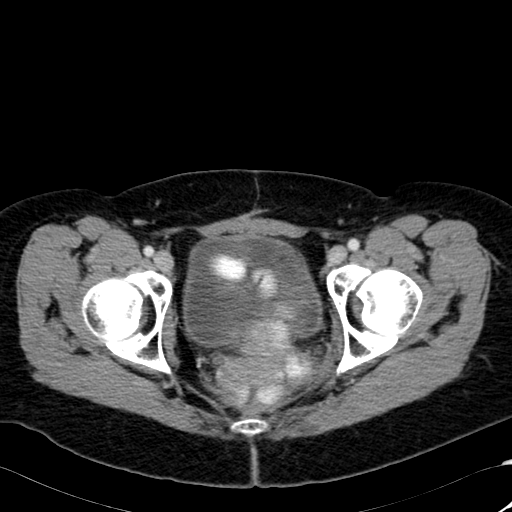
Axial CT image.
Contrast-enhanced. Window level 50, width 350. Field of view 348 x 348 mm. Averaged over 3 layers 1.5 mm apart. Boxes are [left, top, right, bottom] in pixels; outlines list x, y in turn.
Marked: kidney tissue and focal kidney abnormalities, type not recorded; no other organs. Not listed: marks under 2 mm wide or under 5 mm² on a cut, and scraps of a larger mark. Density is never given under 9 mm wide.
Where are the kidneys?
The slice lies below the level of the kidneys, by roughly 13 cm; no kidney tissue is cut.
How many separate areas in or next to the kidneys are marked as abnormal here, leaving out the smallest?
None.